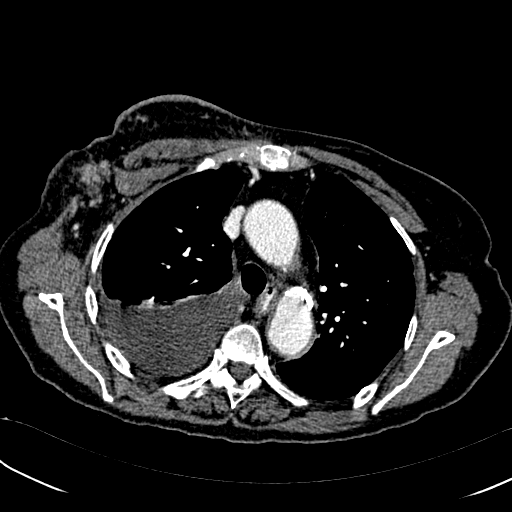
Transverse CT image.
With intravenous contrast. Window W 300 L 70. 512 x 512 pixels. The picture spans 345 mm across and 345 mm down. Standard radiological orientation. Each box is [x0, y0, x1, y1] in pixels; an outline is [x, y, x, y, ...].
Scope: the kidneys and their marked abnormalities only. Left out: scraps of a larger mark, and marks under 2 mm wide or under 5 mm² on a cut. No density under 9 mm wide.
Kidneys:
No kidney is on this slice, which lies roughly 17 cm above the level of the kidney.